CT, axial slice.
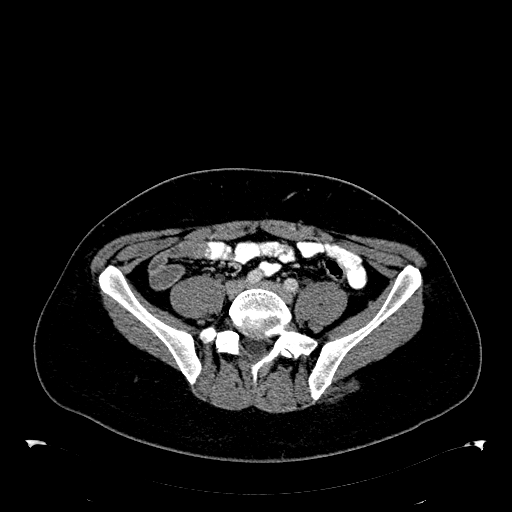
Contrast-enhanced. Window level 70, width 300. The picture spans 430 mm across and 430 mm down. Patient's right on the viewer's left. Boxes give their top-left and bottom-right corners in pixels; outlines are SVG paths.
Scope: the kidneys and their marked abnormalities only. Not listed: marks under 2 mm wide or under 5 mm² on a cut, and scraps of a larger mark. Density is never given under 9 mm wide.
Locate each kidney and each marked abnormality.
This slice is roughly 8 cm below the level of the kidneys and shows no kidney.